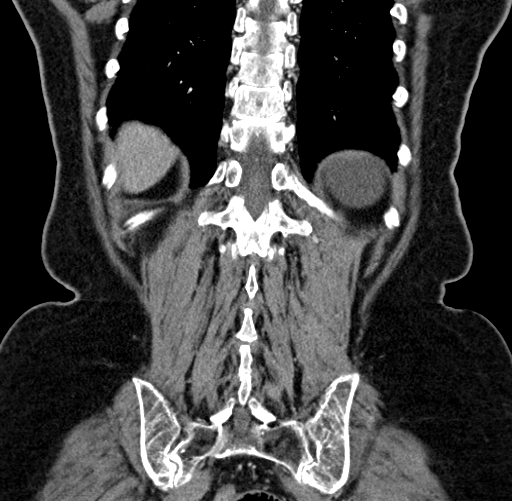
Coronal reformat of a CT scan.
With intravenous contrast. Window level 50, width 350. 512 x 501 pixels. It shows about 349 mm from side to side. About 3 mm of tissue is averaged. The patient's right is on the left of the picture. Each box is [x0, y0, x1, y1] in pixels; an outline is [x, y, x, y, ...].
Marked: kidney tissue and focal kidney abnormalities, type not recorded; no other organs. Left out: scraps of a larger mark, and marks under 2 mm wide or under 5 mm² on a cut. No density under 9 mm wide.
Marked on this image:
The right kidney is not seen on this cut. On the left, this cut meets only the focal lesion; it joins the kidney tissue on other slices.
42 x 34 mm focal lesion of the left kidney, outline [343, 157, 364, 158, 374, 161, 380, 165, 386, 178, 386, 190, 380, 199, 364, 207, 354, 207, 342, 203, 331, 193, 325, 181, 328, 165]; average density 5 HU, near water density.